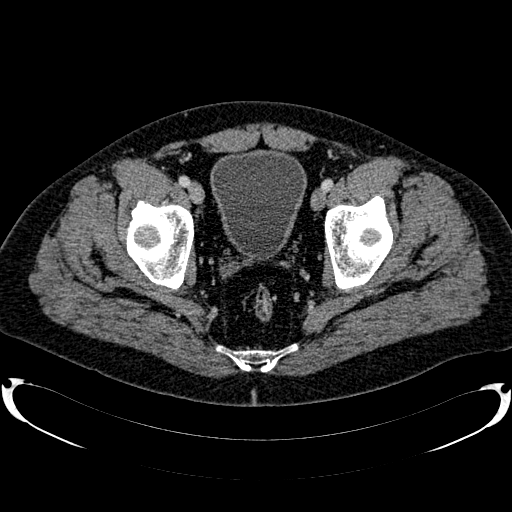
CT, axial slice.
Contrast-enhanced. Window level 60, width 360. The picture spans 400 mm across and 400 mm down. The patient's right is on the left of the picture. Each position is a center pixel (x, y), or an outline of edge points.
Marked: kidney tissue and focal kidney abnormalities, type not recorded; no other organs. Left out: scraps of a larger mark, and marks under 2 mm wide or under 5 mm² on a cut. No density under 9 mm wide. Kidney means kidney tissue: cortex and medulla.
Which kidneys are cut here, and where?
This slice is roughly 17 cm below the level of the kidneys and shows no kidney.
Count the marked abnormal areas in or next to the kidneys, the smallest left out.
None.